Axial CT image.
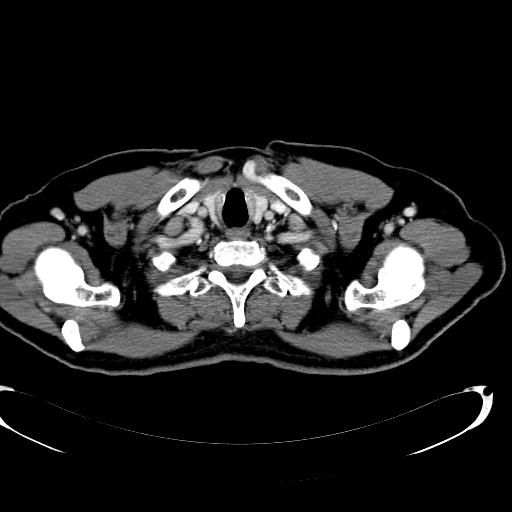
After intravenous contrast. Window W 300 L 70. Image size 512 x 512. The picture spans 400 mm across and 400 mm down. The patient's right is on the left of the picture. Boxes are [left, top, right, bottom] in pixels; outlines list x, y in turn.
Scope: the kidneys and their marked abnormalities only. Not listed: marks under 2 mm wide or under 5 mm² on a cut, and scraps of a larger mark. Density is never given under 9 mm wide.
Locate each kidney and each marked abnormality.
No kidney is on this slice, which lies about 29 cm above the level of the kidney.